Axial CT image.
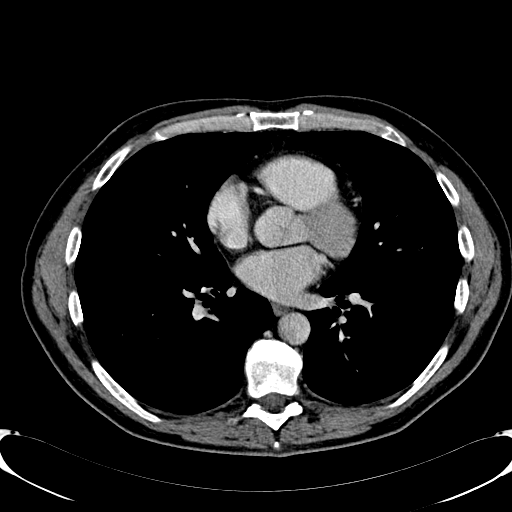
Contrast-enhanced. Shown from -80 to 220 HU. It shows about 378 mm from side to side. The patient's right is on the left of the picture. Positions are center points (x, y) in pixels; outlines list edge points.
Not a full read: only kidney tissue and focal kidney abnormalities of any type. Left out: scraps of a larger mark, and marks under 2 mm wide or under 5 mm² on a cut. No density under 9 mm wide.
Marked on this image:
The slice lies above the level of the kidney, by about 13 cm; no kidney tissue is cut.